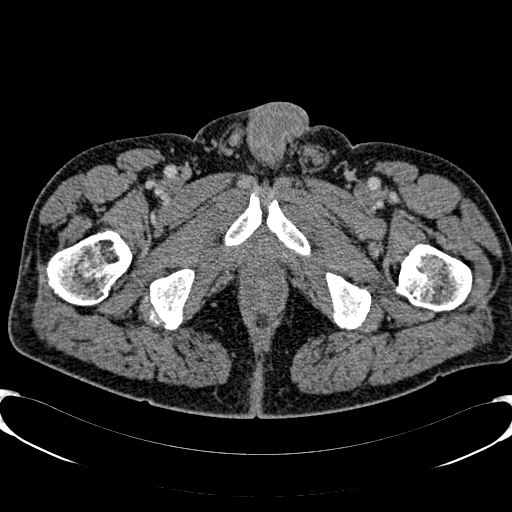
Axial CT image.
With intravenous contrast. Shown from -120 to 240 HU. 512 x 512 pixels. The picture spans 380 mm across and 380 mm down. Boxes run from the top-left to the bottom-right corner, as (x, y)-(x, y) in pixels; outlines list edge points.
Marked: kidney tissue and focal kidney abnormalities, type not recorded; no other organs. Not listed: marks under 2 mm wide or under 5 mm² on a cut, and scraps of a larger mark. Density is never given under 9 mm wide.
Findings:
No kidney is on this slice, which lies roughly 21 cm below the level of the kidneys.